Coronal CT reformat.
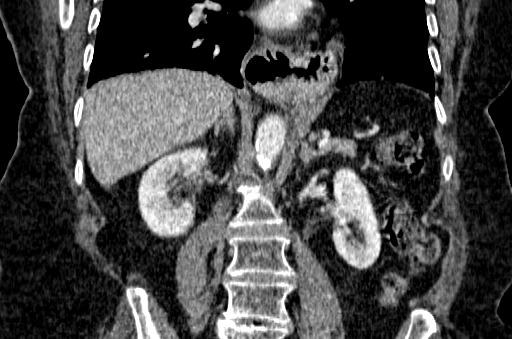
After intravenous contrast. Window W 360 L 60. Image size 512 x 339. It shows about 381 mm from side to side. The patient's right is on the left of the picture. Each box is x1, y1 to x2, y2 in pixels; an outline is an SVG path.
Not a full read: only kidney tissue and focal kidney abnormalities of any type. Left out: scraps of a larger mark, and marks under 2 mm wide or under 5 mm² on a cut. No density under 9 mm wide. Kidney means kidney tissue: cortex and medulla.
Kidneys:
The right renal parenchyma is at x1=137 y1=147 x2=208 y2=238. The left renal parenchyma is at x1=331 y1=167 x2=382 y2=272.
No focal abnormality is marked in either kidney on this image.